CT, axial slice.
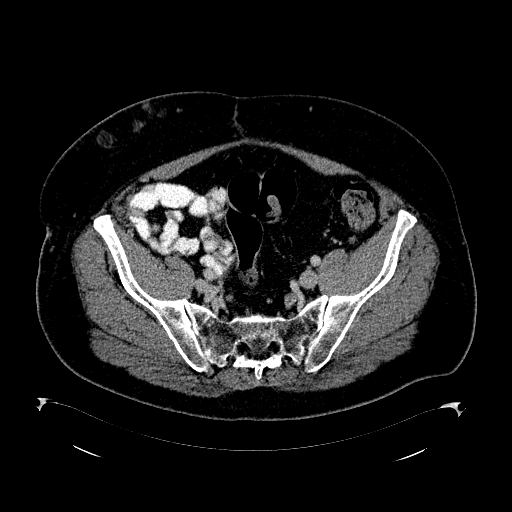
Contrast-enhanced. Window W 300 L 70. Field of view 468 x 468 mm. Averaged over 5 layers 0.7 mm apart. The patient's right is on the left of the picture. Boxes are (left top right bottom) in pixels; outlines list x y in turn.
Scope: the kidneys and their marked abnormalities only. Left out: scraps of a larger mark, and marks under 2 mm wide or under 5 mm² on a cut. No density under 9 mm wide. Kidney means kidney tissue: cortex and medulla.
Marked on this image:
This slice is about 13 cm below the level of the kidneys and shows no kidney.